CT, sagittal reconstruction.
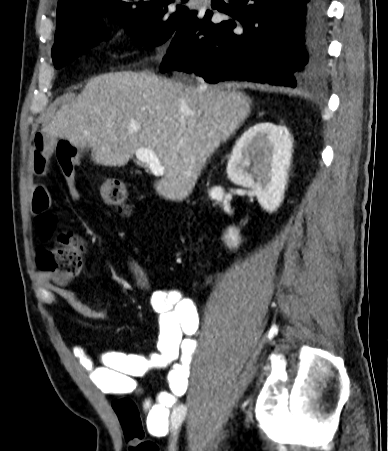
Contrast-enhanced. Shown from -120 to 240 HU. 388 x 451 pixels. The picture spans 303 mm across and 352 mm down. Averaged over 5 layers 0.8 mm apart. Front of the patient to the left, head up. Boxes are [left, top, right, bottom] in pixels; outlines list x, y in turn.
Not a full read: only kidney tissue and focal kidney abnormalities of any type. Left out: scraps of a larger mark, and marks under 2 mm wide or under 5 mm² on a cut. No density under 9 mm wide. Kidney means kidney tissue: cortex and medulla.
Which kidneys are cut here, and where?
Right kidney tissue: in two parts, outline [228, 230, 234, 230, 239, 233, 239, 245, 237, 247, 231, 247, 227, 244, 225, 233] and outline [260, 122, 272, 122, 285, 127, 288, 130, 293, 142, 292, 156, 283, 198, 279, 206, 273, 211, 265, 210, 260, 205, 256, 197, 253, 196, 246, 187, 231, 182, 226, 173, 229, 156, 238, 139, 249, 128].
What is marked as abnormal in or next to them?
None to list on this cut.